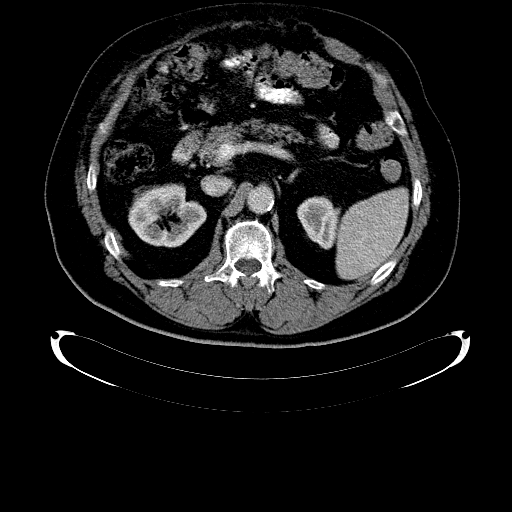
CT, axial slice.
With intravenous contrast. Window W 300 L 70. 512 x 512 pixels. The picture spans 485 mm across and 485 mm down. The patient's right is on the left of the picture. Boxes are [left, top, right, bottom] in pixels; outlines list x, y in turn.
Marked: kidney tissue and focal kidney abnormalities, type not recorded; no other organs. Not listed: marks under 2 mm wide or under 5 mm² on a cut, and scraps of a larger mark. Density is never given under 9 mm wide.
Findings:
Right kidney [127, 183, 208, 249]; the slice crosses its upper pole. The left renal parenchyma is at [296, 195, 341, 251], cut through its upper pole.
- Right renal abnormality, at [151, 235, 156, 240]; only its edge is cut here.
No abnormality is recorded in the left kidney on this cut.